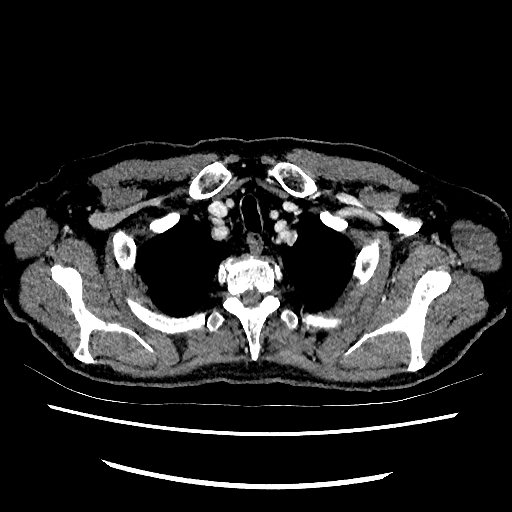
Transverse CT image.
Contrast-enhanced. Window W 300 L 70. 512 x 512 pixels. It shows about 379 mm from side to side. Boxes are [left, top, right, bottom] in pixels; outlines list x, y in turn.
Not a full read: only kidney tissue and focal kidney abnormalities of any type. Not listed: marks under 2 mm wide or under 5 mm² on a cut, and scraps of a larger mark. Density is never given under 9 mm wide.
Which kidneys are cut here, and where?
This slice is about 26 cm above the level of the kidneys and shows no kidney.
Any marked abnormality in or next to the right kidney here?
No.
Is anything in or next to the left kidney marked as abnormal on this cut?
No.